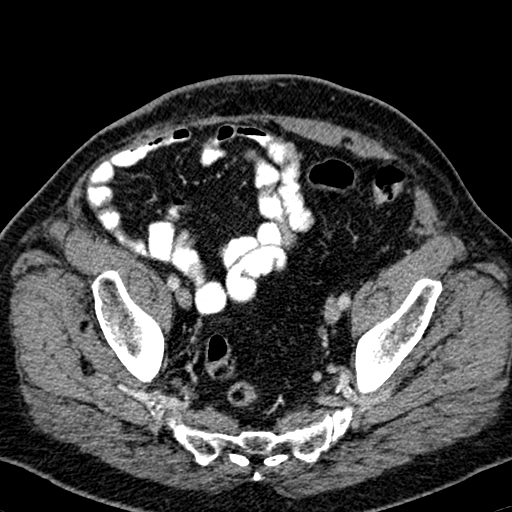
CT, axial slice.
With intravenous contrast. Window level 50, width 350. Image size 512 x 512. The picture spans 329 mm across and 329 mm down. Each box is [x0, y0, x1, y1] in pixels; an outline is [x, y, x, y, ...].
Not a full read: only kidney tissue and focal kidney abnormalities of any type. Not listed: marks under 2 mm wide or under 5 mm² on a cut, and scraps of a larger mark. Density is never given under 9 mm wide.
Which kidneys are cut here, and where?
No kidney is on this slice, which lies roughly 11 cm below the level of the kidneys.
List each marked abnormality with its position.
None.